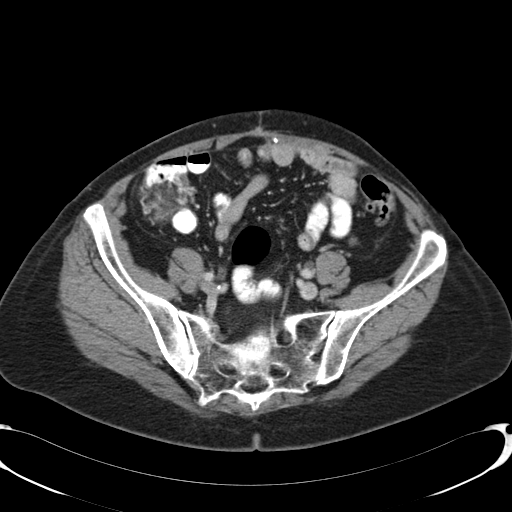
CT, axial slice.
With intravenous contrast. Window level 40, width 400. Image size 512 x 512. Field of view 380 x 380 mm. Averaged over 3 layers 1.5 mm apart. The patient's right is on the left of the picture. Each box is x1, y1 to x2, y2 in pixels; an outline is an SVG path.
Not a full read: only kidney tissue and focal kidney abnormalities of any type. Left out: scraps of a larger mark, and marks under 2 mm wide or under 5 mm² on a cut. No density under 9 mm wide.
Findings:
This slice is about 7 cm below the level of the kidneys and shows no kidney.